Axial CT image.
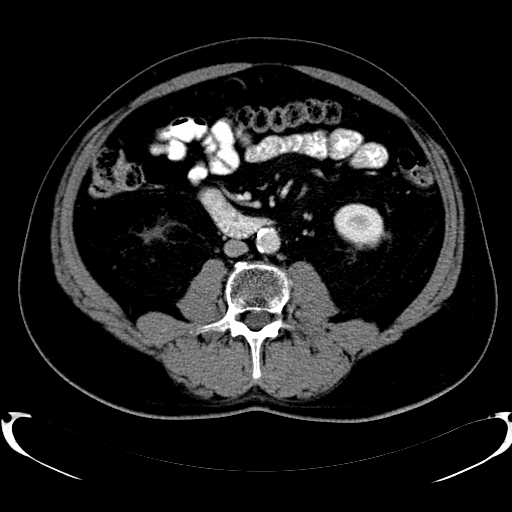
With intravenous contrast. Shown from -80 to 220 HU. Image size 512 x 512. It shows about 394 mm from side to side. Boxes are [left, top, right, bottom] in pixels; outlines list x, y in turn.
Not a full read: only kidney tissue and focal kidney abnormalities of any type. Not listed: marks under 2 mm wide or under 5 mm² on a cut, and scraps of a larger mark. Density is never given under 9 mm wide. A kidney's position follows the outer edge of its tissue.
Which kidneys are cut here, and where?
This cut lies at the very end of the right kidney. The left renal parenchyma is at [333, 202, 383, 245], cut through its lower pole.
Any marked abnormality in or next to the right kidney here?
No.
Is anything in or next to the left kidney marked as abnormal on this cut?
No. No focal abnormality is marked in the left kidney on this image.